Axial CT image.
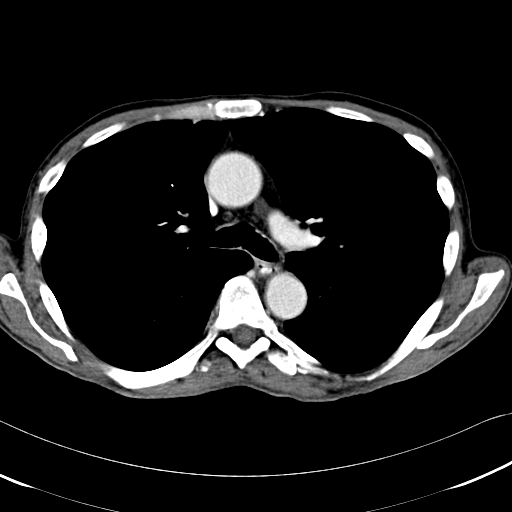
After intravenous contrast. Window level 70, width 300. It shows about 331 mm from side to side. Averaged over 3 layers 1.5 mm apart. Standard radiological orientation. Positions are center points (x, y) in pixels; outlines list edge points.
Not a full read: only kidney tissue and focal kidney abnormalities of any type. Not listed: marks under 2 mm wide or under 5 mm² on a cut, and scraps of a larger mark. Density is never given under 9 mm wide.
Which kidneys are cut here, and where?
The slice lies above the level of the kidneys, by about 14 cm; no kidney tissue is cut.
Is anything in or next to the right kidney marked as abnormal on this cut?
No.
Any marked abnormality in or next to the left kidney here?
No.